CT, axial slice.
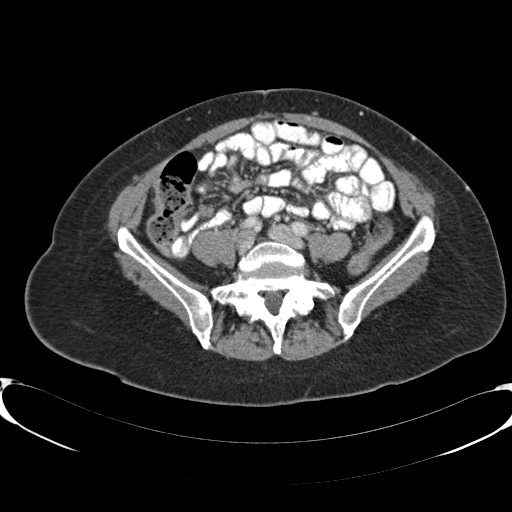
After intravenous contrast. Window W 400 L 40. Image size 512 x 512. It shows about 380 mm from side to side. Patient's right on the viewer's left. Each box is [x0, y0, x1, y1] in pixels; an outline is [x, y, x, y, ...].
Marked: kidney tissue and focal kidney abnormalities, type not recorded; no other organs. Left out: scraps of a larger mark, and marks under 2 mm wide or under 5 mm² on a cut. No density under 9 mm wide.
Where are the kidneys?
The slice lies below the level of the kidneys, by about 5 cm; no kidney tissue is cut.
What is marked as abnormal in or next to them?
None.